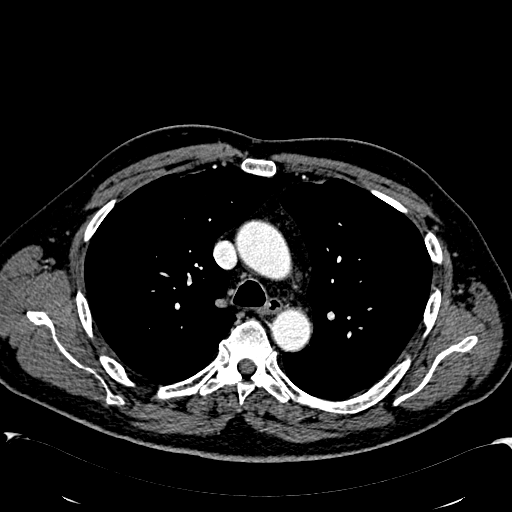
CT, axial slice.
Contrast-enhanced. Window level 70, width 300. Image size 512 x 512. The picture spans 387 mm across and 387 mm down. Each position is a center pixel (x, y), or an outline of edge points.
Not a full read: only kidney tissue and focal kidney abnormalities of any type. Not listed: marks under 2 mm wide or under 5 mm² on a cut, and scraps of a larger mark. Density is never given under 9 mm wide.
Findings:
The slice lies above the level of the kidneys, by about 17 cm; no kidney tissue is cut.